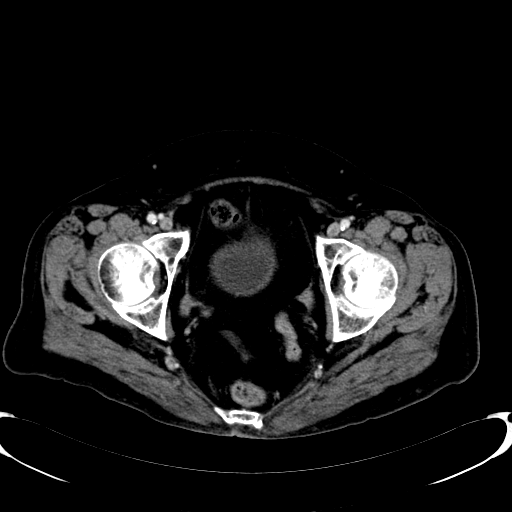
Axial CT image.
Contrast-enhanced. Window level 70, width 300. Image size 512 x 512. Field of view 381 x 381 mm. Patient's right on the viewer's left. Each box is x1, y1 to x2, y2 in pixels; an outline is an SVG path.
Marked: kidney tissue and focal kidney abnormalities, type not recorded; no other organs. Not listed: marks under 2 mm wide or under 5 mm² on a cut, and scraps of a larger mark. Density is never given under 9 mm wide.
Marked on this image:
No kidney is on this slice, which lies about 12 cm below the level of the kidney.